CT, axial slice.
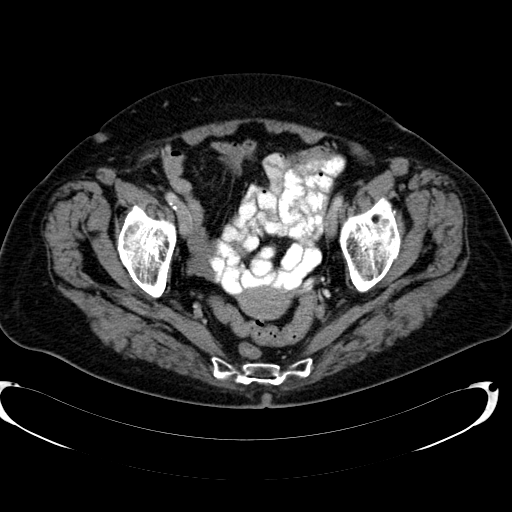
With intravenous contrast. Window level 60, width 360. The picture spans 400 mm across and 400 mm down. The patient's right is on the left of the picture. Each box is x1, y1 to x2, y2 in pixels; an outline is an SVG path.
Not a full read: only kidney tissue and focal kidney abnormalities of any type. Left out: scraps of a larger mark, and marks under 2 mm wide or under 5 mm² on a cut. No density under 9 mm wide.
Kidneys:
The slice lies below the level of the kidneys, by roughly 10 cm; no kidney tissue is cut.